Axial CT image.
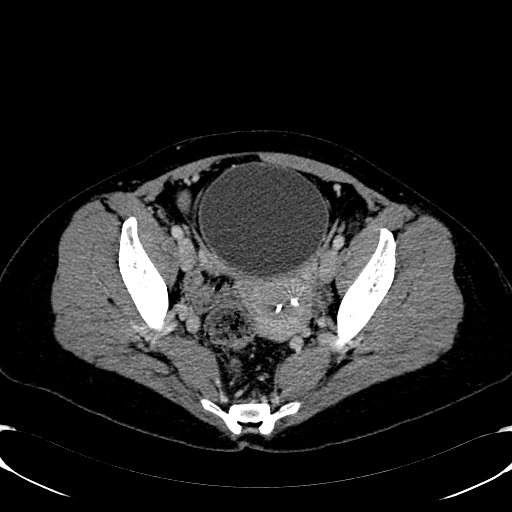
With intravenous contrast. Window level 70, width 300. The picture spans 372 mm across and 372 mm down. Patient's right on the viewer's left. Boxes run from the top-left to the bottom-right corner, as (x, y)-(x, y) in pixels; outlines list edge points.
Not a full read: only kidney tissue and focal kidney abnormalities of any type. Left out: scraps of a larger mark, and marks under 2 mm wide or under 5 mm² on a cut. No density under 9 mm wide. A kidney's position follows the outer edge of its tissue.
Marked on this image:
This slice is about 10 cm below the level of the kidneys and shows no kidney.